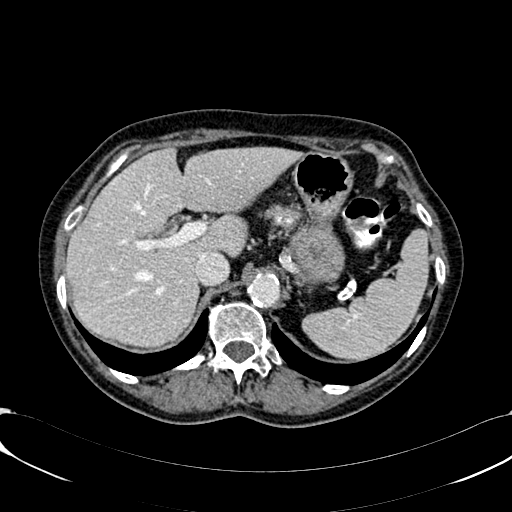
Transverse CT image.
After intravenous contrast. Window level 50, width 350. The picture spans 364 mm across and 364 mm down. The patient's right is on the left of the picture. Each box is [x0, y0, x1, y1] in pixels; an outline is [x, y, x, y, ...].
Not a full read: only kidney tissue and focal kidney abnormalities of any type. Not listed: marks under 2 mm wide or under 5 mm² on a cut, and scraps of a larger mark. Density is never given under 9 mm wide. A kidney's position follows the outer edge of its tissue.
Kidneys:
No kidney is on this slice, which lies about 3 cm above the level of the kidneys.